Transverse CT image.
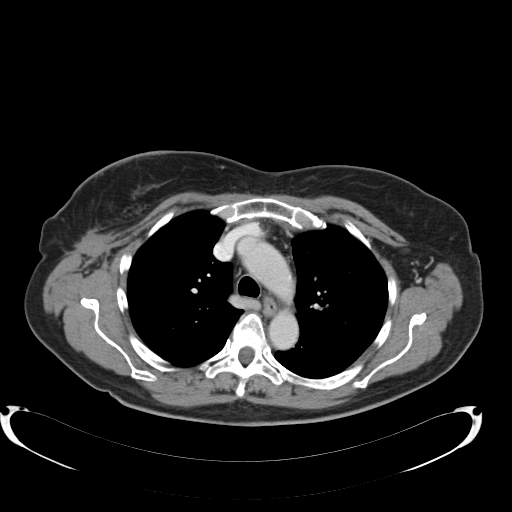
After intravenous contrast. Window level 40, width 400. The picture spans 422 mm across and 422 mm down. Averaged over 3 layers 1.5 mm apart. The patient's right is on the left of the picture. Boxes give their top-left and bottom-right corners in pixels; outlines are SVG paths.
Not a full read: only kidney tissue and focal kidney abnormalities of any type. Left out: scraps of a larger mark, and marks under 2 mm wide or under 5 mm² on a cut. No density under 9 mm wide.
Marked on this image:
No kidney is on this slice, which lies about 17 cm above the level of the kidneys.